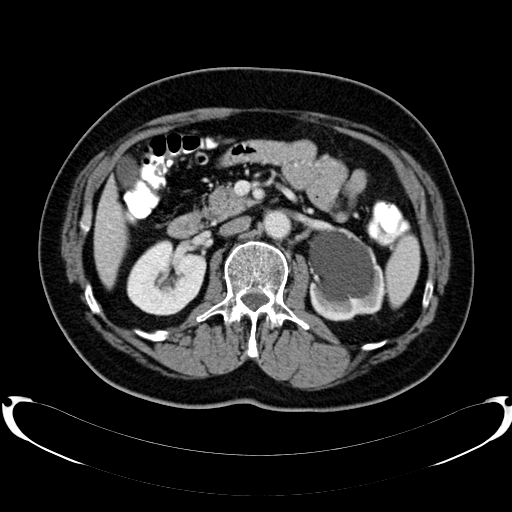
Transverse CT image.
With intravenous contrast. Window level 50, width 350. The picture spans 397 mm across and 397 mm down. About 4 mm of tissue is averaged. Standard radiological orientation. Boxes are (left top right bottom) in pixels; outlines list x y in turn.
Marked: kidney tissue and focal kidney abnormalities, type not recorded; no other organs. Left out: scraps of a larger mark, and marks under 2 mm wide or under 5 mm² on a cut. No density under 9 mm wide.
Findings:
The right renal parenchyma is at (125 240 208 318). The left renal parenchyma is at (308 263 386 323); the slice crosses its mid portion.
No focal abnormality is recorded in either kidney on this cut.